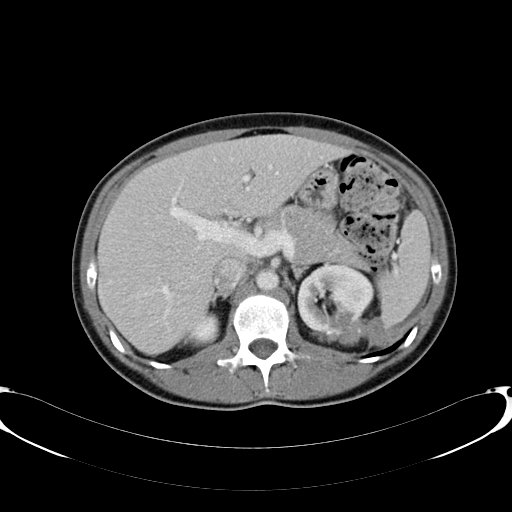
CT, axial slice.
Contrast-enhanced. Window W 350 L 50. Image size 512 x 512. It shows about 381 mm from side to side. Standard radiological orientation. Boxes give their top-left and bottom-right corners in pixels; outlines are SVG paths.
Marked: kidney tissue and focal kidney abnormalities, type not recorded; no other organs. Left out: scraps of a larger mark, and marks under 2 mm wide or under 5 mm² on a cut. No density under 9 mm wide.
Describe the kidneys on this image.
Right kidney tissue: outline M209 316L216 318L218 325V331L211 341L206 343H199L194 340L191 332L195 329L197 324L201 320Z, at the level of its upper third. Left kidney tissue: outline M334 265L346 266L365 277L368 280L371 287L373 288V297L369 304L361 313L360 321L347 322L344 324L345 326L340 328L337 332L326 336L323 334H317L306 324L299 312L298 296L300 287L312 273L318 269Z.
Abnormality of the left kidney, posterolateral part, 63 mm, outline M376 318H380L384 322L385 327L388 329L393 327L398 323H412L406 331L397 337V339H395L394 341L390 342L385 346H370L369 339L367 337H360L354 345H345L339 343L338 341L330 343L328 341V336L344 326L346 322H369Z; average density 65 HU, close to the kidney tissue beside it (about 80 HU).
No abnormality is recorded in the right kidney on this cut.